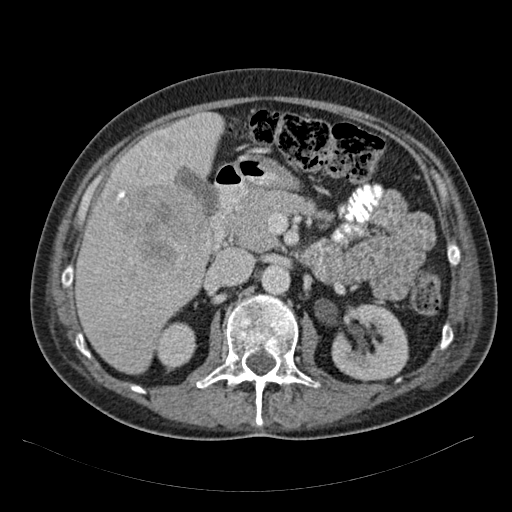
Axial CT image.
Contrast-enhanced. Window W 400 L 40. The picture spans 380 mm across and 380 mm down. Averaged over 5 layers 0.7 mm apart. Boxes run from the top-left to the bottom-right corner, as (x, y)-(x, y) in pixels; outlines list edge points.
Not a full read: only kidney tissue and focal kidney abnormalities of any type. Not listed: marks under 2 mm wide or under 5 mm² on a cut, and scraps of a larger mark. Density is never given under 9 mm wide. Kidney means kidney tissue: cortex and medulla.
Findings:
Right kidney (157, 323)-(197, 370), at the level of its upper pole. The left renal parenchyma is at (331, 303)-(411, 382).
No focal abnormality is marked in either kidney on this image.